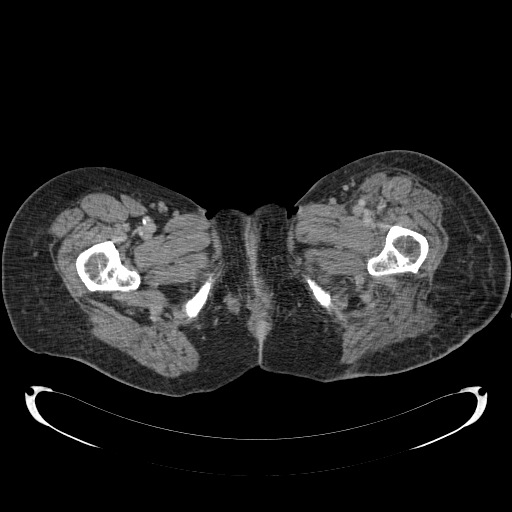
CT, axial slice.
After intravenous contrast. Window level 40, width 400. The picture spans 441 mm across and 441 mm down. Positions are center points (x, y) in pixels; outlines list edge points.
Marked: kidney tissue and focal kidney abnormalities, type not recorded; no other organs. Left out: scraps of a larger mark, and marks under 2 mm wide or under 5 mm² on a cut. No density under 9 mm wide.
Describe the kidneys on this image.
The slice lies below the level of the kidneys, by about 18 cm; no kidney tissue is cut.